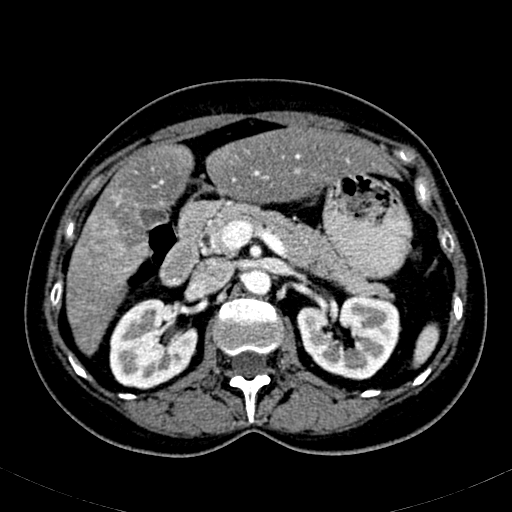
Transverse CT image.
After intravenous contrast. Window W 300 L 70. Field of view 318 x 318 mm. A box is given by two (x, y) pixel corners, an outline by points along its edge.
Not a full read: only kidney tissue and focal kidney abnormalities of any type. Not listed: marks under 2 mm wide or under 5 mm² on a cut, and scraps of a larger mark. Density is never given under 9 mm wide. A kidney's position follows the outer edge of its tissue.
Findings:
Right kidney tissue: outline (152, 299) (158, 299) (164, 302) (162, 317) (163, 318) (157, 326) (157, 346) (161, 350) (167, 348) (182, 333) (188, 329) (194, 329) (196, 332) (195, 349) (187, 366) (181, 372) (166, 382) (149, 388) (125, 386) (115, 378) (110, 366) (111, 337) (118, 322) (127, 312) (138, 304), cut through its interpolar region. Left kidney tissue: outline (361, 297) (375, 301) (391, 303) (396, 307) (399, 315) (399, 335) (391, 354) (385, 363) (373, 375) (365, 379) (342, 376) (330, 372) (318, 364) (305, 350) (297, 321) (298, 314) (302, 309) (307, 307) (317, 309) (324, 316) (324, 334) (328, 336) (336, 344) (340, 345) (346, 350) (351, 350) (355, 346) (356, 338) (352, 335) (352, 329) (349, 327) (345, 327) (341, 324) (339, 319) (344, 302) (350, 299); the slice crosses its interpolar region.
No abnormality is recorded in either kidney on this cut.